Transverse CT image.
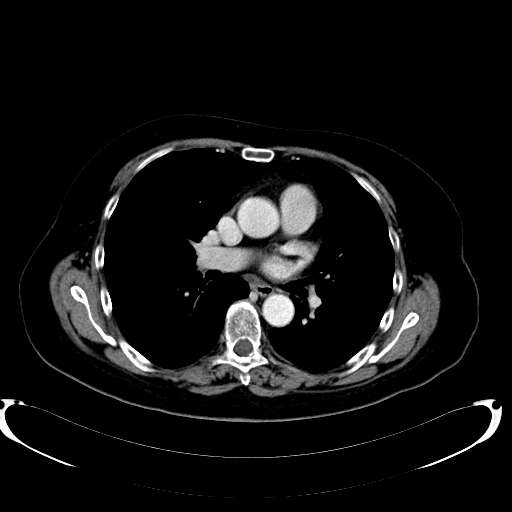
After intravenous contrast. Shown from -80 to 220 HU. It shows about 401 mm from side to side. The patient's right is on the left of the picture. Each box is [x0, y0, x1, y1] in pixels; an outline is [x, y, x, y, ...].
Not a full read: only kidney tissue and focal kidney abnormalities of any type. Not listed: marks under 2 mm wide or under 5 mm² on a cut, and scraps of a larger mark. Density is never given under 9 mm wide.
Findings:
This slice is roughly 13 cm above the level of the kidneys and shows no kidney.